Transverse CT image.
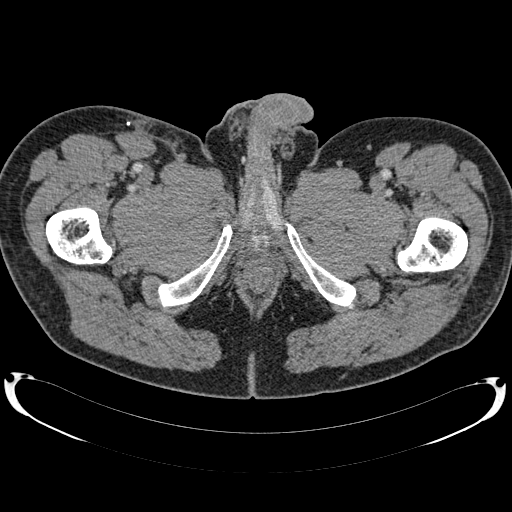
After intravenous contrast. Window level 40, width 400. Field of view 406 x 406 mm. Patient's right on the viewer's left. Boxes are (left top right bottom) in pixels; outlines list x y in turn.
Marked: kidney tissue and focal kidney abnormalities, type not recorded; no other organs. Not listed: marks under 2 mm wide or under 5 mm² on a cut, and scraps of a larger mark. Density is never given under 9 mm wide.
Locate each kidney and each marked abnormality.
This slice is about 25 cm below the level of the kidneys and shows no kidney.